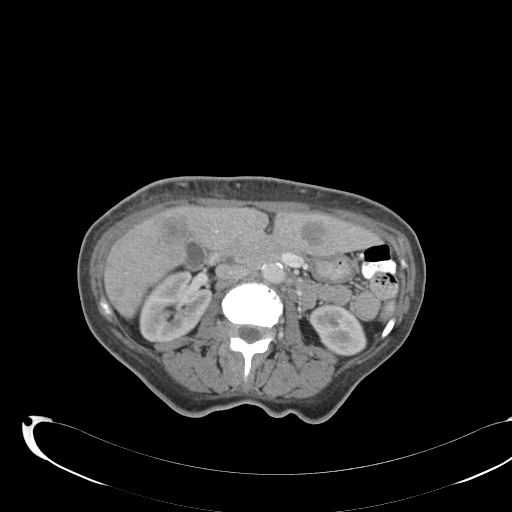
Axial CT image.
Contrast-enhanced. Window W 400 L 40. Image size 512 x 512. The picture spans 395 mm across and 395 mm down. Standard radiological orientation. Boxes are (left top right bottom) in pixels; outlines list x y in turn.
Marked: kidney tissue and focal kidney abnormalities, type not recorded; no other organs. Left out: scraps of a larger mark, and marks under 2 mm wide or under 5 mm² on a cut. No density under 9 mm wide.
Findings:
Right kidney (139 269 212 342), at the level of its middle third. Left kidney (308 305 367 357), at the level of its lower third.
No lesion is recorded in either kidney on this cut.